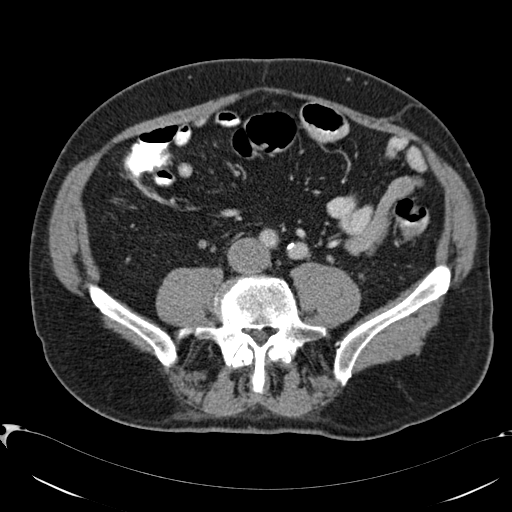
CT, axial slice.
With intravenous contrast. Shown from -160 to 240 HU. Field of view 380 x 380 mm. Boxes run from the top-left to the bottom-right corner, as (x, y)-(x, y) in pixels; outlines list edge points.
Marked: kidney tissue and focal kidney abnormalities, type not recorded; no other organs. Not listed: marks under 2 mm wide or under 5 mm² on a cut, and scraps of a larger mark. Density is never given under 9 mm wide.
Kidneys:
The slice lies below the level of the kidney, by about 4 cm; no kidney tissue is cut.